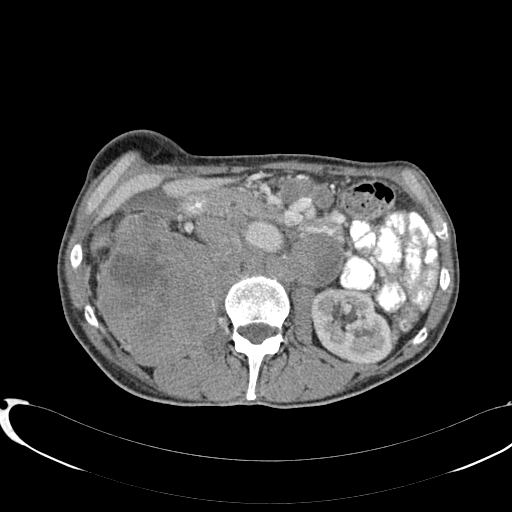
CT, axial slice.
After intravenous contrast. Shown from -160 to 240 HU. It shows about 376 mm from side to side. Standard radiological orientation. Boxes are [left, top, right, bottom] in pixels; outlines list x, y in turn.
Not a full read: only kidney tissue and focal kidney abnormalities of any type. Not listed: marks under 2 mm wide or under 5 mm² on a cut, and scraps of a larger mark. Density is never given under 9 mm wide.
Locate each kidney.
The right renal parenchyma is at [89, 227, 112, 253]. Left kidney tissue: [310, 288, 395, 365].
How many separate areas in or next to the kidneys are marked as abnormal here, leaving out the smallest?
None.
No abnormality is recorded in either kidney on this cut.